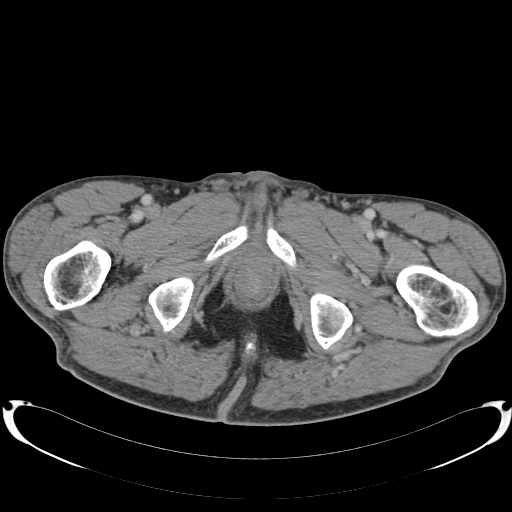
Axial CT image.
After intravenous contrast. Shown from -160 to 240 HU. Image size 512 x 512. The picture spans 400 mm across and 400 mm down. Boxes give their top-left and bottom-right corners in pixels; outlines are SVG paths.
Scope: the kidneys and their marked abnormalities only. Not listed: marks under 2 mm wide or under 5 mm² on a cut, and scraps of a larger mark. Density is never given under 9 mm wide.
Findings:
No kidney is on this slice, which lies about 19 cm below the level of the kidneys.